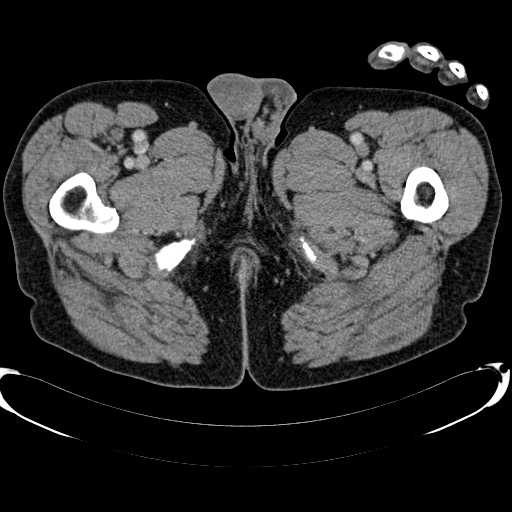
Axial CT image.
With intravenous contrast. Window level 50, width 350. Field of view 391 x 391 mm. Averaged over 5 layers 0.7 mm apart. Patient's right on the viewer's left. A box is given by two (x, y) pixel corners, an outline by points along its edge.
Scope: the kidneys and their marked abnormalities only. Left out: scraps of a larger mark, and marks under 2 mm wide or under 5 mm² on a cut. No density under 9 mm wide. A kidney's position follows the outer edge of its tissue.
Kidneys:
This slice is roughly 25 cm below the level of the kidneys and shows no kidney.